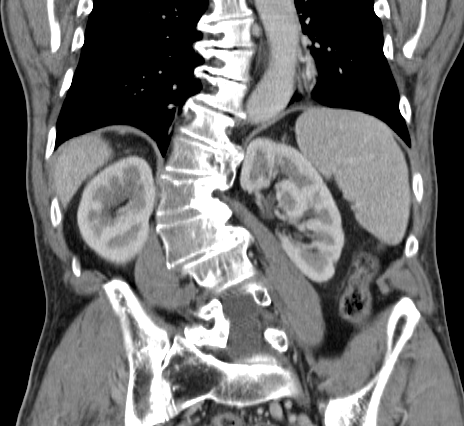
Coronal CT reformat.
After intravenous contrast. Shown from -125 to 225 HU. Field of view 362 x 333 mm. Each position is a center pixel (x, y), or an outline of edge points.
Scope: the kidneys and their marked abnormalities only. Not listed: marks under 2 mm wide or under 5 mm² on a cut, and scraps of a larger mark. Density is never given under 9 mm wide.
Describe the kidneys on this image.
Right kidney tissue: outline (130, 154) (136, 154) (142, 158) (149, 166) (155, 188) (155, 202) (152, 213) (148, 218) (148, 224) (150, 229) (147, 241) (141, 251) (133, 259) (127, 263) (117, 264) (98, 255) (88, 246) (83, 240) (82, 234) (79, 230) (77, 215) (83, 192) (93, 177) (115, 162) (123, 158) (126, 158). Left kidney tissue: outline (258, 138) (270, 139) (277, 143) (284, 143) (297, 150) (305, 159) (307, 159) (315, 167) (318, 174) (329, 189) (335, 204) (338, 207) (341, 215) (344, 244) (339, 260) (335, 266) (334, 274) (328, 282) (320, 284) (309, 279) (298, 268) (282, 246) (279, 239) (280, 233) (289, 235) (294, 240) (299, 240) (304, 244) (308, 245) (310, 245) (312, 243) (312, 239) (305, 232) (303, 232) (303, 230) (297, 224) (293, 224) (285, 220) (283, 210) (279, 207) (278, 202) (276, 200) (275, 187) (277, 182) (275, 180) (270, 181) (268, 186) (266, 186) (260, 192) (257, 193) (246, 192) (240, 184) (241, 170) (245, 160) (247, 148) (251, 142).
No abnormality is recorded in either kidney on this cut.